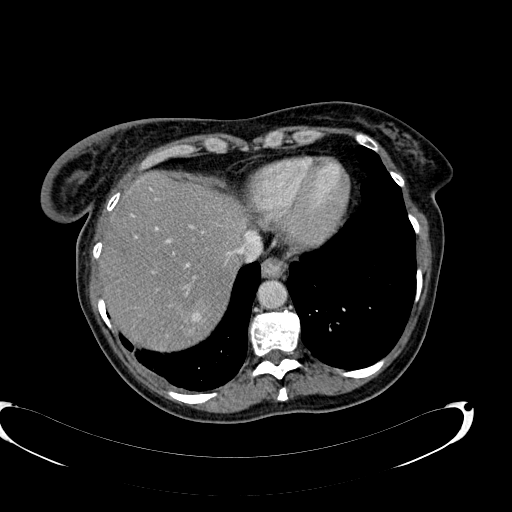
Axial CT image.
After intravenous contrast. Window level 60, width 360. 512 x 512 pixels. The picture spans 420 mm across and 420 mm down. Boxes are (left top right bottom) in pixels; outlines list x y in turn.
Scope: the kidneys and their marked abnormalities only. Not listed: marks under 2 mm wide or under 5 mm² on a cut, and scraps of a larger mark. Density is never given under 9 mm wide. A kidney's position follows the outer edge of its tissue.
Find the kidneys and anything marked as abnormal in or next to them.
The slice lies above the level of the kidneys, by about 4 cm; no kidney tissue is cut.